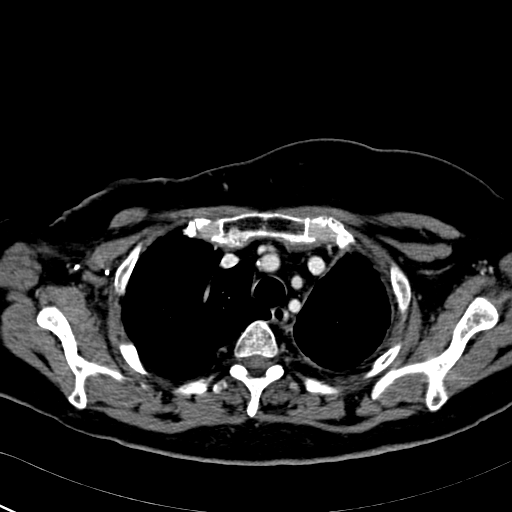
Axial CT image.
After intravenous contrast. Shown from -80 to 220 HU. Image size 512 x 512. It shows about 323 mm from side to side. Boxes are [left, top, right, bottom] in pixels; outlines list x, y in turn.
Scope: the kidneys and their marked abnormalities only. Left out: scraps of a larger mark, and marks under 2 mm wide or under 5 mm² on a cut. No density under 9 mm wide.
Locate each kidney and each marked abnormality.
No kidney is on this slice, which lies roughly 22 cm above the level of the kidneys.